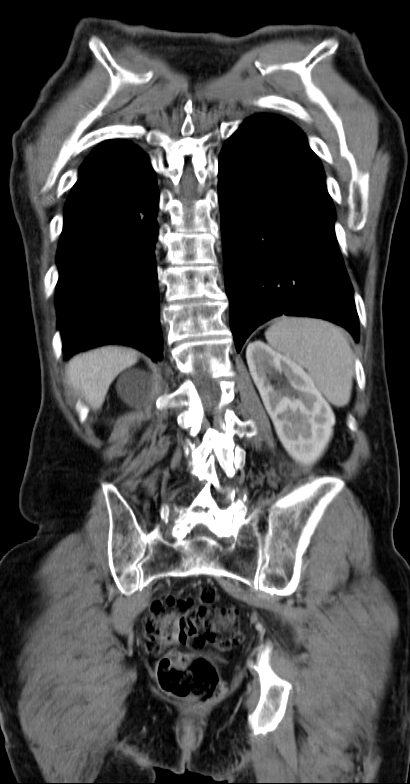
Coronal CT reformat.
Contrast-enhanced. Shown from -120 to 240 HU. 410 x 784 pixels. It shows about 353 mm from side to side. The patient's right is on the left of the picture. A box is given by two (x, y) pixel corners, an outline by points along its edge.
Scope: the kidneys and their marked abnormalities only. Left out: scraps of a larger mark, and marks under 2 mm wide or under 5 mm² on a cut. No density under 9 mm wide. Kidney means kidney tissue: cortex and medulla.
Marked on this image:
No right kidney tissue is outlined on this cut, only the lesion. Left kidney tissue: (244, 338)-(337, 466).
- 38 by 32 mm lesion of the right kidney, at (116, 368)-(156, 408); average density 10 HU, near water density.